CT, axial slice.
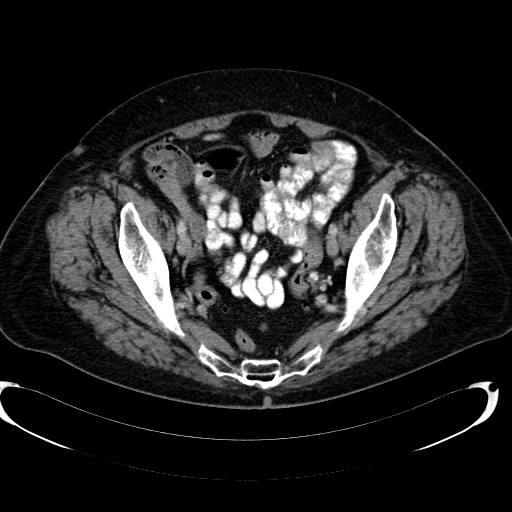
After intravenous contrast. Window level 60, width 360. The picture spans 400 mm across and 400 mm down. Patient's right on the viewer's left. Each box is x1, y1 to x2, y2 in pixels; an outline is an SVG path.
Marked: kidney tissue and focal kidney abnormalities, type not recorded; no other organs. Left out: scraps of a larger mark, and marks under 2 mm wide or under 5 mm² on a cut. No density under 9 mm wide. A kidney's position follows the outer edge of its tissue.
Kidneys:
The slice lies below the level of the kidneys, by roughly 9 cm; no kidney tissue is cut.